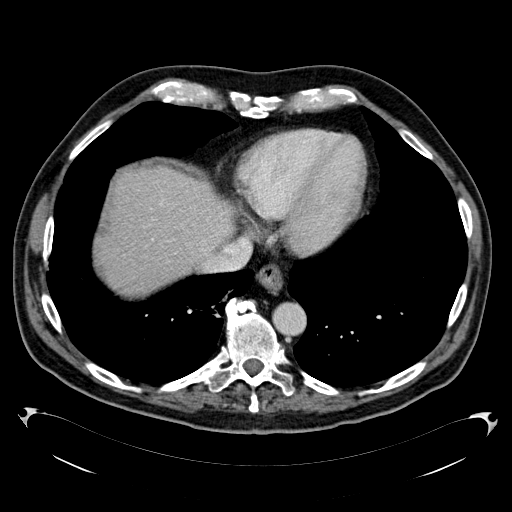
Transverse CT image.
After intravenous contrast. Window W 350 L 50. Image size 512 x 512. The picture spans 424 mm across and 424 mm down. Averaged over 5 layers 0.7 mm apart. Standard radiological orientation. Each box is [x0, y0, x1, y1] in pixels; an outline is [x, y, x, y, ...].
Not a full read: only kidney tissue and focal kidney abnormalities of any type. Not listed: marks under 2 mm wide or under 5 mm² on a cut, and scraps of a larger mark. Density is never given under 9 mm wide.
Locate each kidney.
No kidney is on this slice, which lies about 7 cm above the level of the kidney.
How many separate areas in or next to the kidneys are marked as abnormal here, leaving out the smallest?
None.